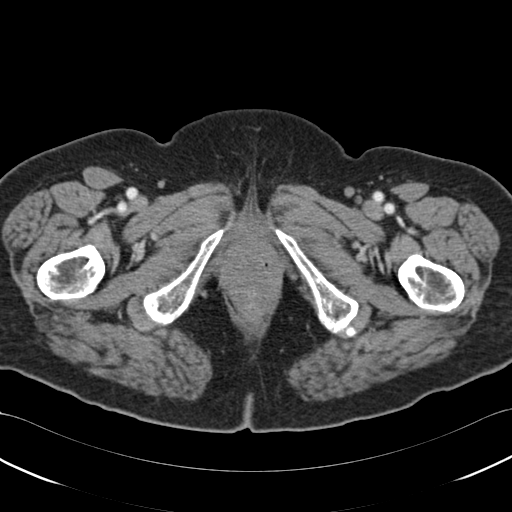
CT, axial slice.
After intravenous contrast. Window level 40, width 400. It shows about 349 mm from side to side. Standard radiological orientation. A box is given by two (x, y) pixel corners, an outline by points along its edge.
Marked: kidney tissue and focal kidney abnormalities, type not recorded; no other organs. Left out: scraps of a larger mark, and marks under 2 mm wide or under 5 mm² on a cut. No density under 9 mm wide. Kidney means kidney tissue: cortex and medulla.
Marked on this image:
This slice is roughly 21 cm below the level of the kidneys and shows no kidney.